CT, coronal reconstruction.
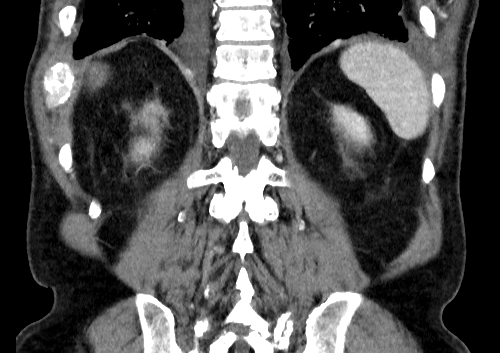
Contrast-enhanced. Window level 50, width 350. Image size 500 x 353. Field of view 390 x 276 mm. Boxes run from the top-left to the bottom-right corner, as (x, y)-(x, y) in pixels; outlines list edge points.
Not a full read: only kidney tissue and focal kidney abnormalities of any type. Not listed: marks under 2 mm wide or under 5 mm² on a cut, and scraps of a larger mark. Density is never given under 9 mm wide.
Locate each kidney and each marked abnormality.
Right kidney tissue: in two parts, outline (147, 140) (153, 144) (154, 149) (151, 153) (147, 155) (138, 156) (136, 154) (136, 148) (138, 144) and outline (152, 104) (159, 106) (161, 109) (161, 113) (156, 120) (149, 120) (144, 115) (145, 109) (149, 105). The left renal parenchyma is at (332, 105)-(373, 146).
No abnormality is recorded in either kidney on this cut.